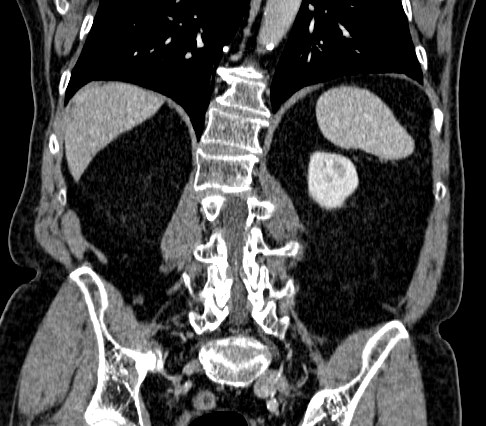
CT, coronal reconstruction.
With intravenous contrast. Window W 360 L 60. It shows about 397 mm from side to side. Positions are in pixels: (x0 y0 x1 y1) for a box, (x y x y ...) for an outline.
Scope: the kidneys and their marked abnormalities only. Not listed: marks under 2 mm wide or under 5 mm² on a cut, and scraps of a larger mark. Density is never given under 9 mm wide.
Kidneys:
No right kidney on this image. Left kidney tissue: (306 149 360 210).
No focal lesion is recorded in the left kidney on this cut.